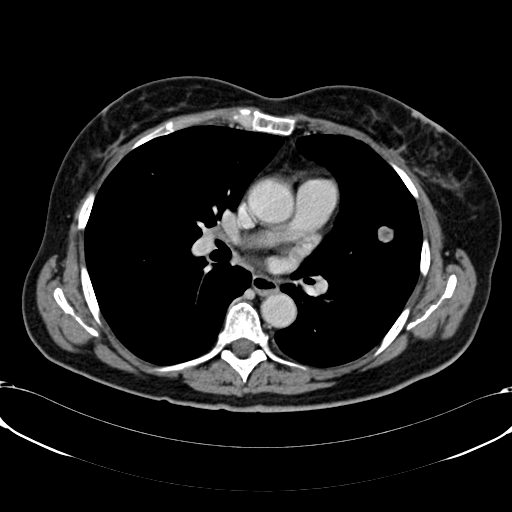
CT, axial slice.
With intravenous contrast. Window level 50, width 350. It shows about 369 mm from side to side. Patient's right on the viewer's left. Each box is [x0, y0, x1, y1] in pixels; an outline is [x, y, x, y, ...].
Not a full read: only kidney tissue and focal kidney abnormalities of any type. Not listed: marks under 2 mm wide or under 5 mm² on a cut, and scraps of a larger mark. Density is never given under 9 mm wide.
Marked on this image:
No kidney is on this slice, which lies roughly 13 cm above the level of the kidneys.